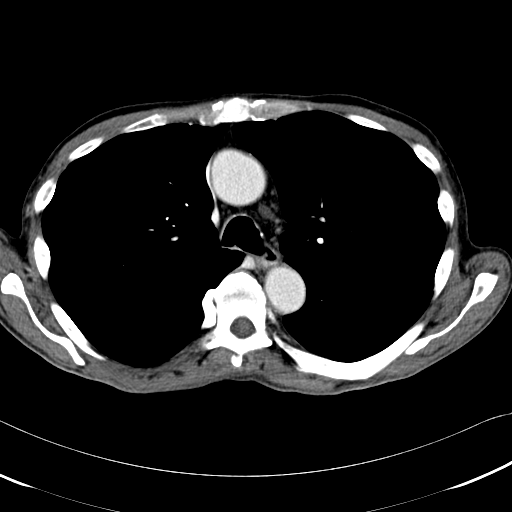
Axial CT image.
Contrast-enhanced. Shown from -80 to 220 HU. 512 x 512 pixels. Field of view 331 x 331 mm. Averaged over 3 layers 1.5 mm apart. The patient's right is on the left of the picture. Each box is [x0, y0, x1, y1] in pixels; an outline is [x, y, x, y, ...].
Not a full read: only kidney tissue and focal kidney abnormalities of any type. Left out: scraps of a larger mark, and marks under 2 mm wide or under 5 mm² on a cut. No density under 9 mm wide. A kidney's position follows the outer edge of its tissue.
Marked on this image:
No kidney is on this slice, which lies roughly 15 cm above the level of the kidneys.